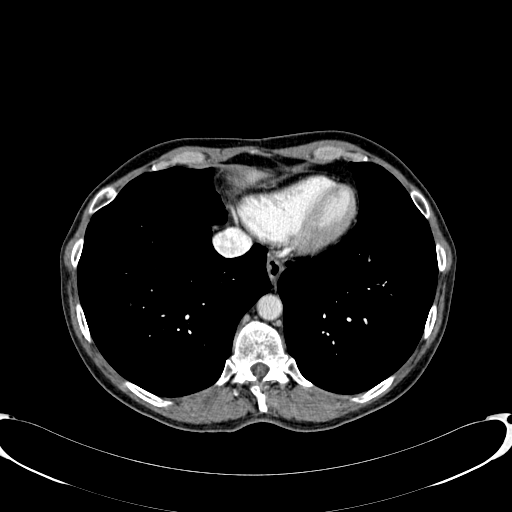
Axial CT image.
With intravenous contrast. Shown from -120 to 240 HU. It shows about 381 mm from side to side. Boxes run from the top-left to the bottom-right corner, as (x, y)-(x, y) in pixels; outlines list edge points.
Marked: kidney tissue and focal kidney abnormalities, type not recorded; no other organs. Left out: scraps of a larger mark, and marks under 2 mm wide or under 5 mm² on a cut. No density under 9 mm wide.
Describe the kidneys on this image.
No kidney is on this slice, which lies about 5 cm above the level of the kidneys.